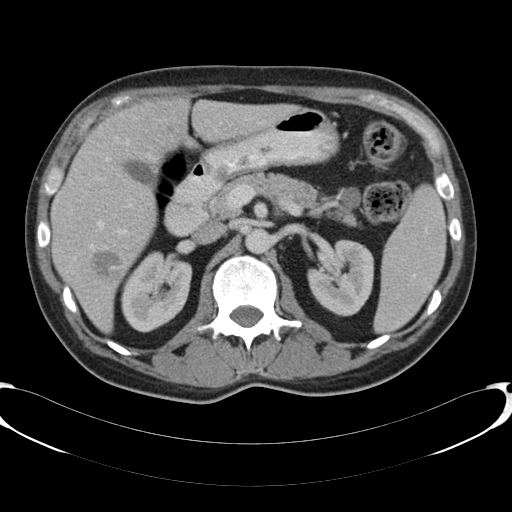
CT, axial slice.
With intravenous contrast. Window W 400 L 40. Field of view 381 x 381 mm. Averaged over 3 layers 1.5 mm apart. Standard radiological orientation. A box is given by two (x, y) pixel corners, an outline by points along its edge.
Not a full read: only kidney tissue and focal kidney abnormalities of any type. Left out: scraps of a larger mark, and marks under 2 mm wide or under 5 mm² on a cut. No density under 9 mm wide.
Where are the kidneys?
The right renal parenchyma is at (120, 251)-(194, 334). Left kidney (306, 238)-(376, 318), cut through its middle third.
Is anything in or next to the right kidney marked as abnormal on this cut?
No. No focal abnormality is marked in the right kidney on this image.
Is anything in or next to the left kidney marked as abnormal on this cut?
No. No lesion is recorded in the left kidney on this cut.